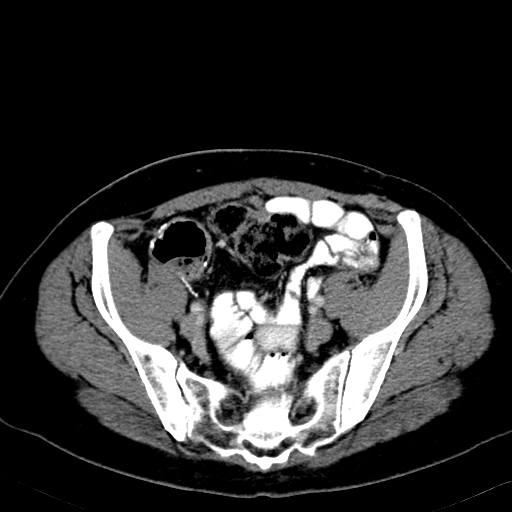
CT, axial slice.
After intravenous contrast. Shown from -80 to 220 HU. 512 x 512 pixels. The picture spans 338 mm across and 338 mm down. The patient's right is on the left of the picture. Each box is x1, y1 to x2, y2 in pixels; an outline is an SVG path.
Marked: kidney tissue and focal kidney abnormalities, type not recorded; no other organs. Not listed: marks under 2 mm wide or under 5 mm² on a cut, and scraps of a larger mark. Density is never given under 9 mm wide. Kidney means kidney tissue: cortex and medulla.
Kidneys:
The slice lies below the level of the kidneys, by roughly 8 cm; no kidney tissue is cut.